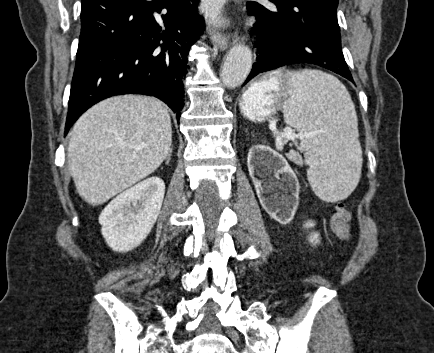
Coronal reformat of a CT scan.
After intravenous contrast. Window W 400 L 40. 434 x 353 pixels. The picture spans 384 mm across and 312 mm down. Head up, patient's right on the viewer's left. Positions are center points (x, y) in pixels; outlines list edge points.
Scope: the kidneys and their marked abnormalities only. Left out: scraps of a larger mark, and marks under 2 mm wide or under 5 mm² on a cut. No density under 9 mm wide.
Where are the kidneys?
Right kidney tissue: outline (149, 176) (158, 176) (163, 180) (164, 183) (163, 201) (162, 205) (160, 206) (160, 210) (154, 225) (150, 229) (147, 236) (136, 247) (129, 250) (116, 250) (111, 247) (106, 241) (102, 231) (103, 227) (99, 217) (107, 204) (116, 196) (127, 189) (135, 186) (136, 184). Left kidney tissue: outline (255, 145) (267, 146) (283, 156) (299, 180) (300, 199) (298, 207) (294, 217) (286, 225) (282, 225) (264, 210) (257, 196) (253, 182) (250, 178) (247, 165) (247, 157) (248, 151).
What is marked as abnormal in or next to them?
No focal abnormality is marked in either kidney on this image.